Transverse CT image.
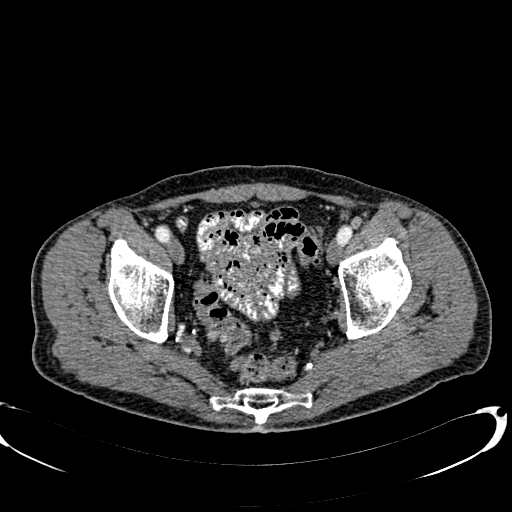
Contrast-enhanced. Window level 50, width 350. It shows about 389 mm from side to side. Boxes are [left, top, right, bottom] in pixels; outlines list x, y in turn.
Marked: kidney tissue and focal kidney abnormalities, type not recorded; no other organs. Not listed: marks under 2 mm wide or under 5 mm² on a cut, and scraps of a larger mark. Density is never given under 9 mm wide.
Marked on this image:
The slice lies below the level of the kidney, by roughly 14 cm; no kidney tissue is cut.